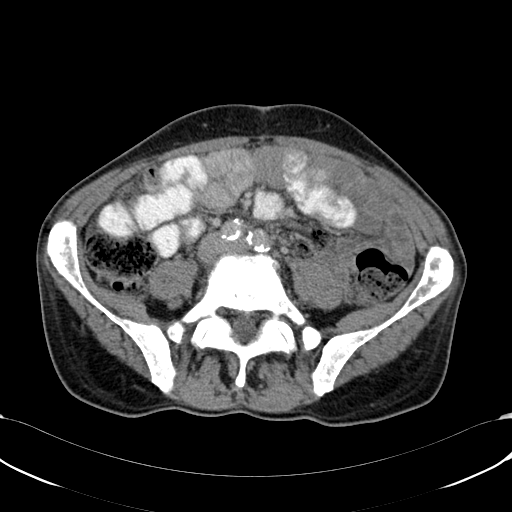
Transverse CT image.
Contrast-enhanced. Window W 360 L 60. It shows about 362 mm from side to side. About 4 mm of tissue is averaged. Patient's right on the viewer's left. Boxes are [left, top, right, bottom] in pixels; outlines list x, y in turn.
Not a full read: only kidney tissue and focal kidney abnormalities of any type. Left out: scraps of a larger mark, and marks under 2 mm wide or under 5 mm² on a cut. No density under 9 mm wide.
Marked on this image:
This slice is roughly 3 cm below the level of the kidneys and shows no kidney.